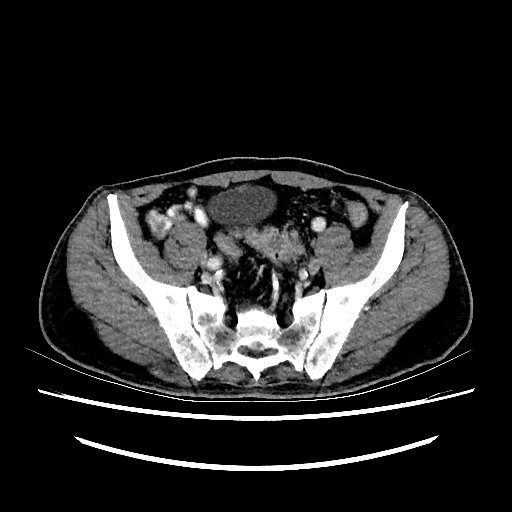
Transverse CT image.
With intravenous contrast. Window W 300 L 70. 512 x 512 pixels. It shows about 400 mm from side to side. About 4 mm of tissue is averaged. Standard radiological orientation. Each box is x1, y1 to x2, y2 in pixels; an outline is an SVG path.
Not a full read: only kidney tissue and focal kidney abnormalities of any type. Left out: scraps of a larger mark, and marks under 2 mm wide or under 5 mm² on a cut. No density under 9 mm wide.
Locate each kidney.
The slice lies below the level of the kidneys, by about 9 cm; no kidney tissue is cut.
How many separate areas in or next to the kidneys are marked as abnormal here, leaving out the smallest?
None.